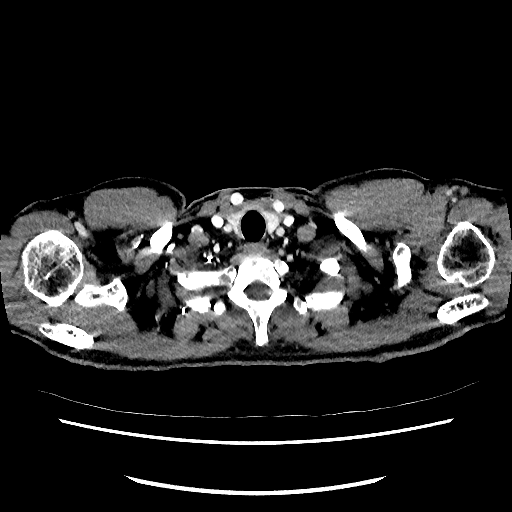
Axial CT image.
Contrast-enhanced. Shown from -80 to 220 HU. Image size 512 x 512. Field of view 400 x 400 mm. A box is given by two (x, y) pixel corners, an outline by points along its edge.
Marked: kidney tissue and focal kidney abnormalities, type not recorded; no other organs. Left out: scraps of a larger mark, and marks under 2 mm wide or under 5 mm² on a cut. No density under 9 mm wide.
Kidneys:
No kidney is on this slice, which lies roughly 29 cm above the level of the kidneys.